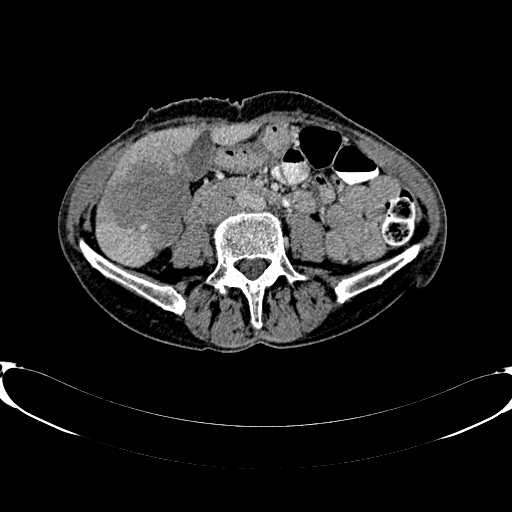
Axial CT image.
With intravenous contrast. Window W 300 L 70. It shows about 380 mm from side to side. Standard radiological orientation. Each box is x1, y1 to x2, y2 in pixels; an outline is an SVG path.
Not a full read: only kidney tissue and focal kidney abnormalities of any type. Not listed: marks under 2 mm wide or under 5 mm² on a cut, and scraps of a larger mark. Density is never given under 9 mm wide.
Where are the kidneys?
No kidney is on this slice, which lies less than 3 cm below the level of the kidneys.
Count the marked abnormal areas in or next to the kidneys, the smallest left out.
None.